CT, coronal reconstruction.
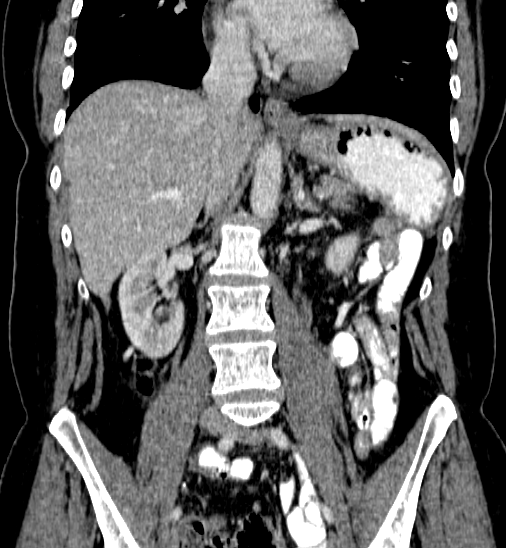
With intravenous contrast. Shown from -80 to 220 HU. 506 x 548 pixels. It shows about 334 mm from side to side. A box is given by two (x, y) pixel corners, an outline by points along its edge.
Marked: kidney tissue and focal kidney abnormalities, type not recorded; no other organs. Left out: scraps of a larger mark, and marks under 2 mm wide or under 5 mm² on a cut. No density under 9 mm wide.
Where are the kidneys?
Right kidney tissue: outline (154, 252) (164, 252) (166, 256) (166, 264) (163, 275) (159, 276) (154, 280) (150, 288) (150, 289) (158, 297) (157, 302) (153, 306) (153, 314) (155, 321) (164, 322) (168, 318) (167, 311) (173, 300) (181, 300) (185, 308) (185, 327) (181, 333) (179, 341) (172, 352) (163, 359) (149, 359) (136, 350) (123, 328) (122, 315) (120, 312) (119, 305) (121, 279) (125, 272) (132, 263) (138, 259) (153, 254). Left kidney tissue: outline (350, 234) (357, 234) (360, 236) (361, 245) (357, 252) (354, 254) (354, 258) (351, 261) (351, 265) (348, 267) (346, 272) (341, 275) (336, 273) (332, 273) (327, 266) (328, 263) (325, 255) (329, 251) (335, 239) (340, 236) (348, 236).
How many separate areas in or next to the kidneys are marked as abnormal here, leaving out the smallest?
None.
No focal abnormality is recorded in either kidney on this cut.